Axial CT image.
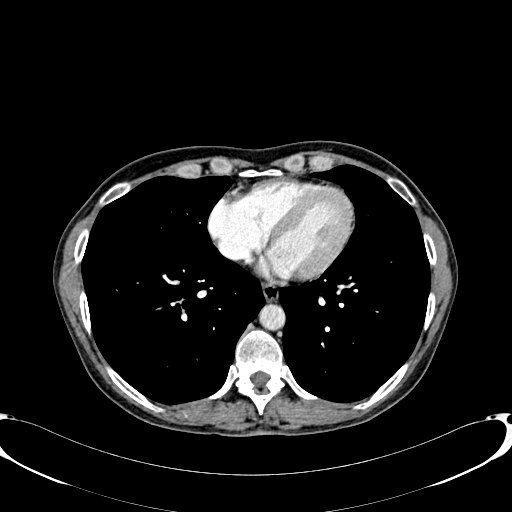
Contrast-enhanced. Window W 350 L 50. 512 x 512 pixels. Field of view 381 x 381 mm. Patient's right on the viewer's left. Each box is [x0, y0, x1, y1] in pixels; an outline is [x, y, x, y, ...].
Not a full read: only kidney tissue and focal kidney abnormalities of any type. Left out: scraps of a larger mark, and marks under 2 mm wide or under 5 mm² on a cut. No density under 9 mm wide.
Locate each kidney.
The slice lies above the level of the kidneys, by about 8 cm; no kidney tissue is cut.
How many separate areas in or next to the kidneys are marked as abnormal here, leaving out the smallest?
None.